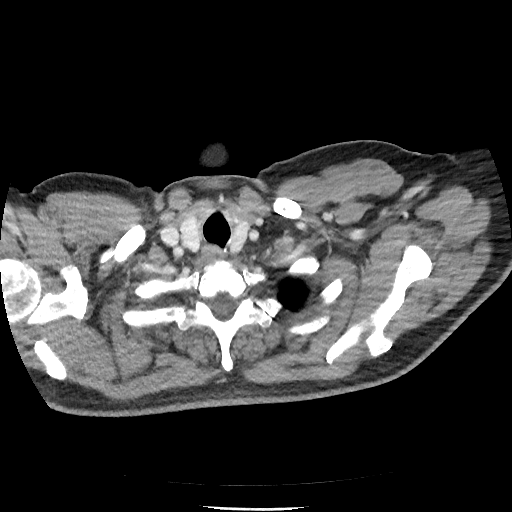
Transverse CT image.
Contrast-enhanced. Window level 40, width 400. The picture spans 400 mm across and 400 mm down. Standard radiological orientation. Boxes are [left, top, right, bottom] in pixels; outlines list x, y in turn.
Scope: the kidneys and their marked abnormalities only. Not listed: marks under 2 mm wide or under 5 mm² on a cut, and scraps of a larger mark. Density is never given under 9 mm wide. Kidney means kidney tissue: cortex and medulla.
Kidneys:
No kidney is on this slice, which lies about 24 cm above the level of the kidney.